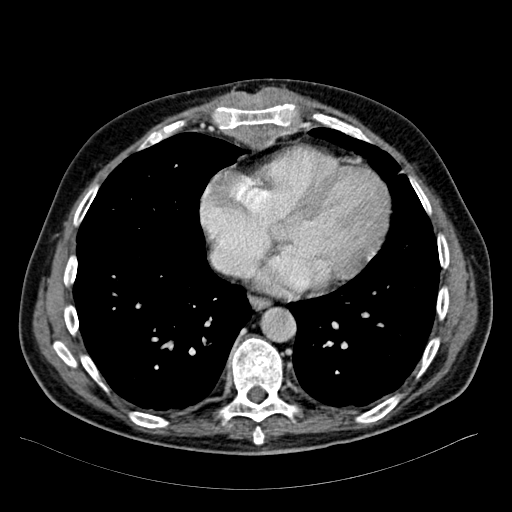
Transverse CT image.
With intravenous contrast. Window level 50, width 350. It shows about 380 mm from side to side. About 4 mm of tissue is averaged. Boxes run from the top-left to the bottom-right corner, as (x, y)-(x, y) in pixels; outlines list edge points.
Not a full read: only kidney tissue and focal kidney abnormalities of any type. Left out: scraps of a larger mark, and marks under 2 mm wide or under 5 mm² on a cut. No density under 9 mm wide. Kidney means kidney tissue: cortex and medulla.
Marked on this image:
No kidney is on this slice, which lies about 9 cm above the level of the kidneys.